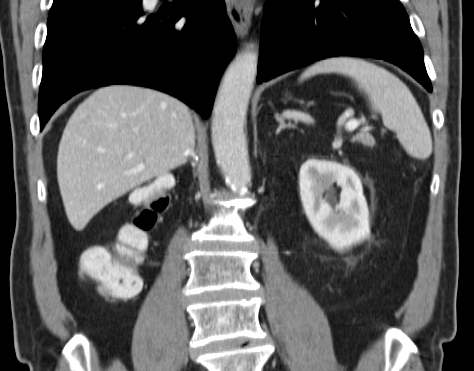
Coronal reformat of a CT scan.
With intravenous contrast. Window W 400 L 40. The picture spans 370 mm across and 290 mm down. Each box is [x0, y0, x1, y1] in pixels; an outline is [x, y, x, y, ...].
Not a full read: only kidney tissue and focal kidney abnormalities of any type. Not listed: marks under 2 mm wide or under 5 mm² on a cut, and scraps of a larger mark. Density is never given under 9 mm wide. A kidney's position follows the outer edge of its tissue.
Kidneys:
No right kidney on this image. The left renal parenchyma is at [297, 157, 372, 252].
The left kidney shows no marked abnormality here.